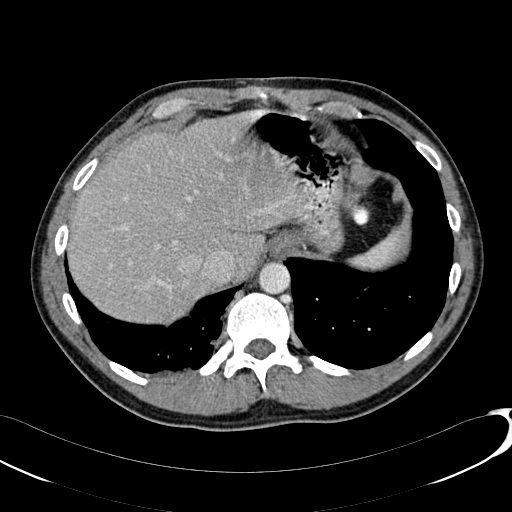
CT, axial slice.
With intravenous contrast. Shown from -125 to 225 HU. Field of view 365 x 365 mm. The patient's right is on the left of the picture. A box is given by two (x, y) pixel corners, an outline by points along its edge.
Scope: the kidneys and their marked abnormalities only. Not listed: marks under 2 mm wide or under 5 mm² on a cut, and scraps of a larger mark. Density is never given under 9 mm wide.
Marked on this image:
This slice is about 3 cm above the level of the kidneys and shows no kidney.